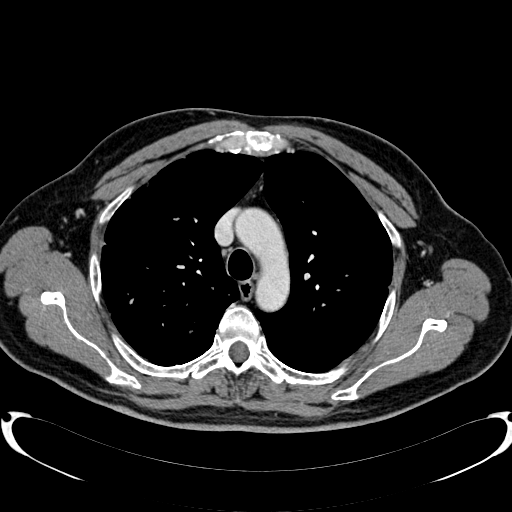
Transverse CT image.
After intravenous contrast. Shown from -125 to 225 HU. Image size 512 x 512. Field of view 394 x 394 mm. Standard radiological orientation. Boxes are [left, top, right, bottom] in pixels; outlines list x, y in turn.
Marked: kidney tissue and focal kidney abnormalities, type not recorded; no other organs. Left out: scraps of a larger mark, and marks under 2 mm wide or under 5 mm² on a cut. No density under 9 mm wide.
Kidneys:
This slice is roughly 19 cm above the level of the kidneys and shows no kidney.